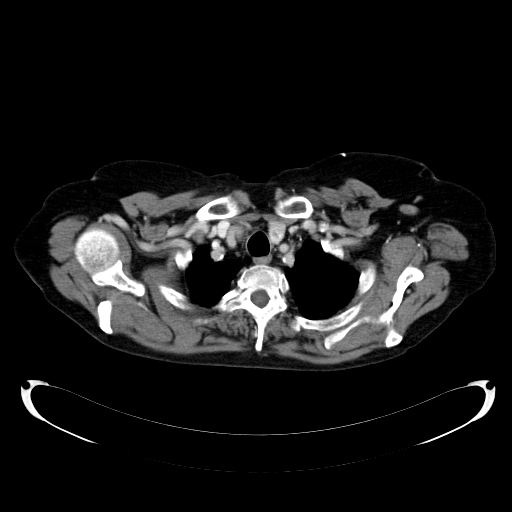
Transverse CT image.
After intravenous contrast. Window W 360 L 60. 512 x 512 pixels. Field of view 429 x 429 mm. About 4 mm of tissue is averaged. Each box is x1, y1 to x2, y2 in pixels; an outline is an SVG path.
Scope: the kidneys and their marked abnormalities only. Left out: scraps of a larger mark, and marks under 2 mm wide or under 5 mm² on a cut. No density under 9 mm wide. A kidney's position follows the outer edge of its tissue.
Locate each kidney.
The slice lies above the level of the kidney, by roughly 22 cm; no kidney tissue is cut.
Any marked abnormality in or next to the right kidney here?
No.
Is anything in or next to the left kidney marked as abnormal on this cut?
No.